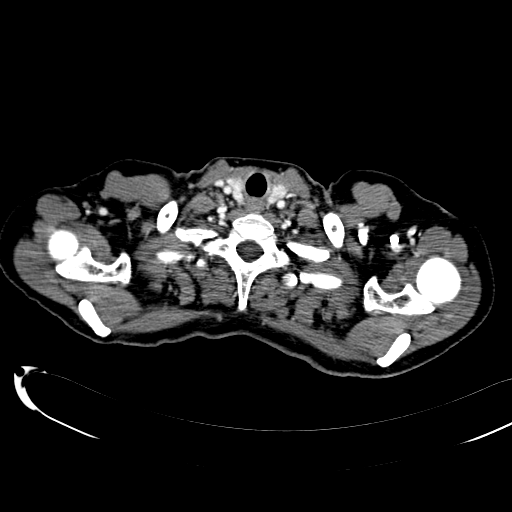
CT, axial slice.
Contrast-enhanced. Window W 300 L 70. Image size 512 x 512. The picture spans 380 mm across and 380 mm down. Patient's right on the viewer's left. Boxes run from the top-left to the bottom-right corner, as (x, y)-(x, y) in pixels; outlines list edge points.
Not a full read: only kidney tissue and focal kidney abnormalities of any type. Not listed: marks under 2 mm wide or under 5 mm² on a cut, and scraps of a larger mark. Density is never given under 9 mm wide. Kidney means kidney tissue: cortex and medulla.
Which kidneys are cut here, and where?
No kidney is on this slice, which lies roughly 24 cm above the level of the kidneys.
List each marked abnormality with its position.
None.